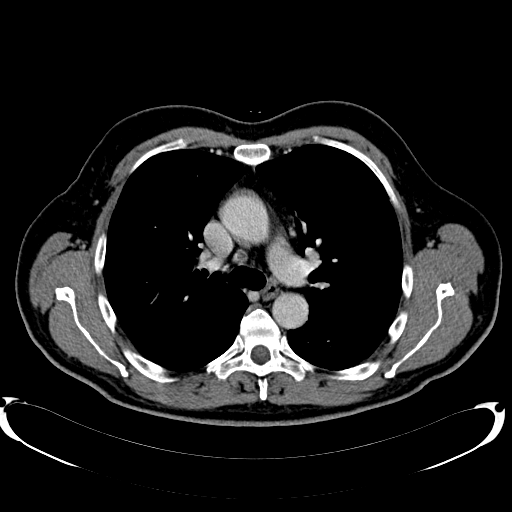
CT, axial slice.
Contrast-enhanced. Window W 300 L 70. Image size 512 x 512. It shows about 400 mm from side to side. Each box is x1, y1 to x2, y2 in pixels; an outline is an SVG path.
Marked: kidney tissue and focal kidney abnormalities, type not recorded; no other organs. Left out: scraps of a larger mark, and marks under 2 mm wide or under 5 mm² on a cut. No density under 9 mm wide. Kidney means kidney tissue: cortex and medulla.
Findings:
No kidney is on this slice, which lies roughly 15 cm above the level of the kidneys.